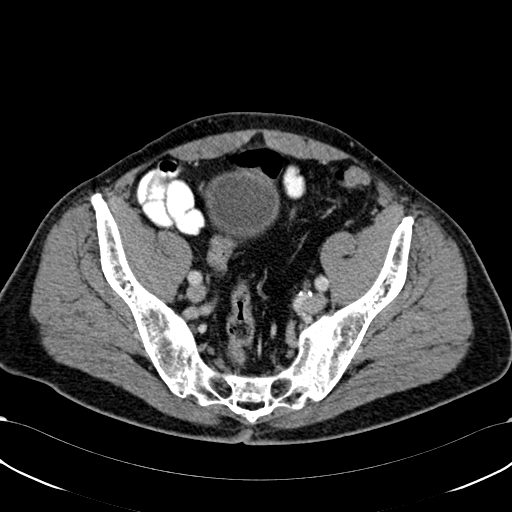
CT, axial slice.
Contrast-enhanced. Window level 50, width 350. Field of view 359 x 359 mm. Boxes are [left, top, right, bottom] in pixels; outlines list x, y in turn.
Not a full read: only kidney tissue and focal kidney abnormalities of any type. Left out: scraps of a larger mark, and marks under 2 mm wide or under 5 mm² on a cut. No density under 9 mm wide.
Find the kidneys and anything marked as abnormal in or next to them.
No kidney is on this slice, which lies about 9 cm below the level of the kidneys.